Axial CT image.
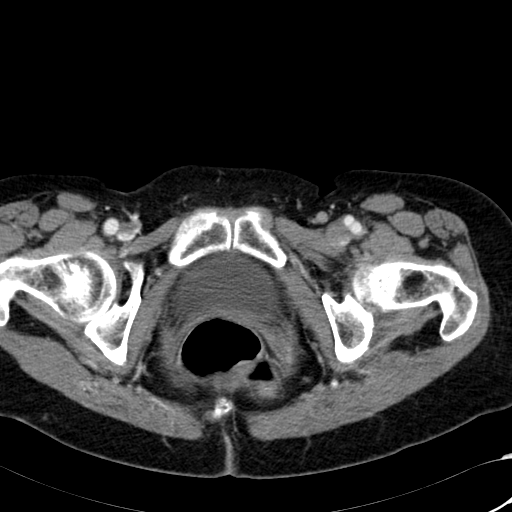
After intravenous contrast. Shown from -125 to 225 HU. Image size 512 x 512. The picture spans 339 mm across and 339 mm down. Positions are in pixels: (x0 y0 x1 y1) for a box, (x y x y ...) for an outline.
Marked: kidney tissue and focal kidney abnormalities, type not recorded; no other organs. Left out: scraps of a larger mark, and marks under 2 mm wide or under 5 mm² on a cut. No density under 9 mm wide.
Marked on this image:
This slice is about 18 cm below the level of the kidney and shows no kidney.